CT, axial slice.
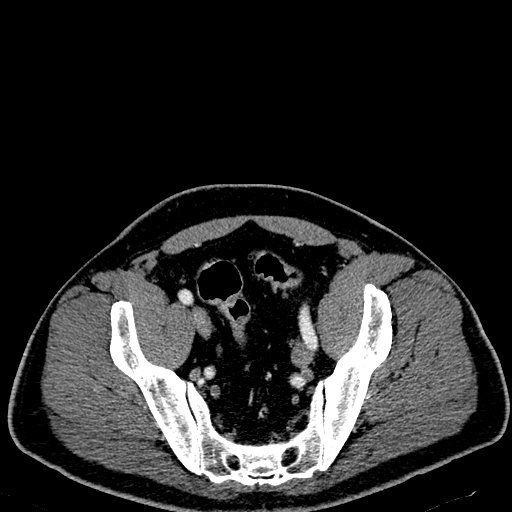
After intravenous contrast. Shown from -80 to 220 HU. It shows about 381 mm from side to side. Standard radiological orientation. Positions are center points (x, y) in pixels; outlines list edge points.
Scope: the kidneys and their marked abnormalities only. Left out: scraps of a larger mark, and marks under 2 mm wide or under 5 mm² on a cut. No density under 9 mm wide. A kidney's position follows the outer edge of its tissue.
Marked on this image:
The slice lies below the level of the kidneys, by roughly 13 cm; no kidney tissue is cut.